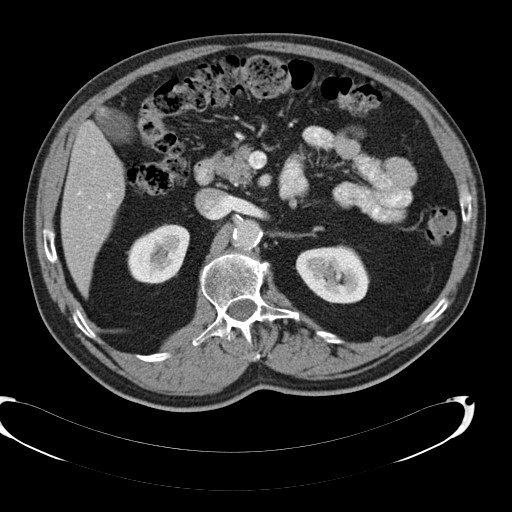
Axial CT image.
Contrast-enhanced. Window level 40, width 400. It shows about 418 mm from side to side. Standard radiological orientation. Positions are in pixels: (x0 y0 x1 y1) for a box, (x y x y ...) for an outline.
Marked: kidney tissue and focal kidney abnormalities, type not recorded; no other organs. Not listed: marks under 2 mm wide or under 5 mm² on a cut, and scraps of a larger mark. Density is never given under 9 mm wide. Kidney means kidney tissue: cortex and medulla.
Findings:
Right kidney tissue: (127 223 191 285), cut through its upper third. The left renal parenchyma is at (294 244 371 305); the slice crosses its upper third.
No focal abnormality is marked in either kidney on this image.